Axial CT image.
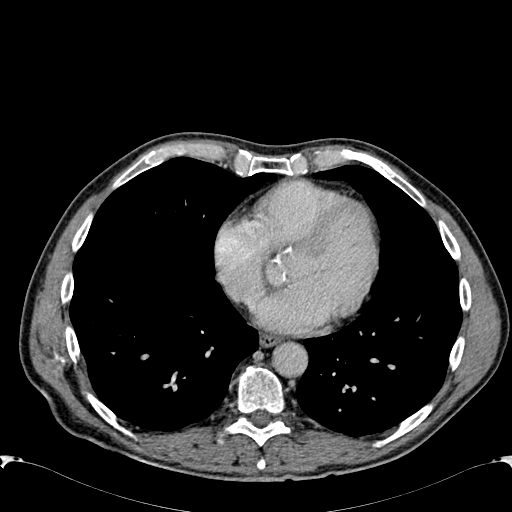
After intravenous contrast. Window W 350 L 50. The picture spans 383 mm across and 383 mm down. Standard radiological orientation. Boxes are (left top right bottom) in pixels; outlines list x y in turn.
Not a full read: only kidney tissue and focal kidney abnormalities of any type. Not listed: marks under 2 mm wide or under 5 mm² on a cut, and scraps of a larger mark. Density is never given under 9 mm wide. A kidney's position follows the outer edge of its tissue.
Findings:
No kidney is on this slice, which lies roughly 7 cm above the level of the kidneys.